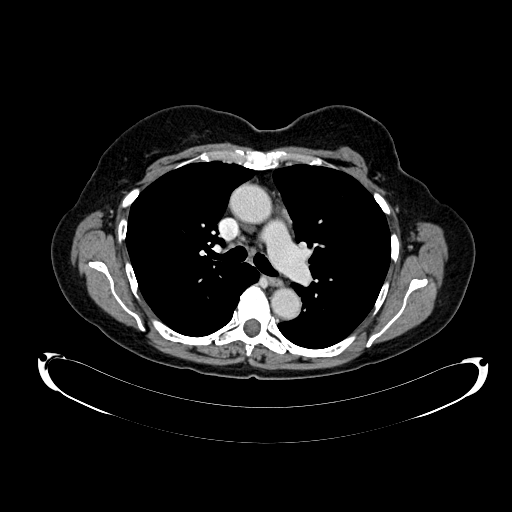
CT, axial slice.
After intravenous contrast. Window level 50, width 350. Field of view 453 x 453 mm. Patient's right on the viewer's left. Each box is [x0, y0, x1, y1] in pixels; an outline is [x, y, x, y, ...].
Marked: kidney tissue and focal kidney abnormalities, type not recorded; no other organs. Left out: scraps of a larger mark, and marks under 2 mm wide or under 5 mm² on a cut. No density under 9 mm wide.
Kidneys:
The slice lies above the level of the kidneys, by about 17 cm; no kidney tissue is cut.